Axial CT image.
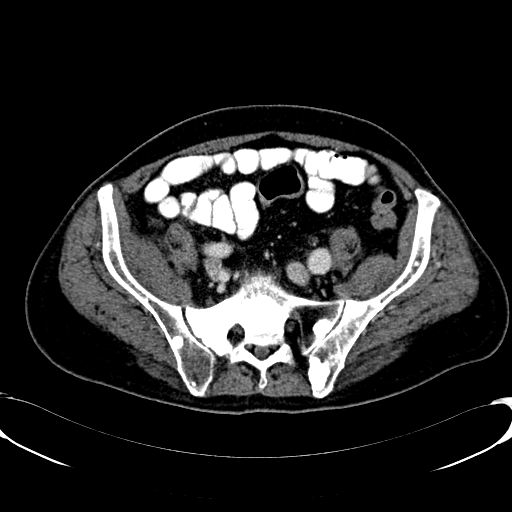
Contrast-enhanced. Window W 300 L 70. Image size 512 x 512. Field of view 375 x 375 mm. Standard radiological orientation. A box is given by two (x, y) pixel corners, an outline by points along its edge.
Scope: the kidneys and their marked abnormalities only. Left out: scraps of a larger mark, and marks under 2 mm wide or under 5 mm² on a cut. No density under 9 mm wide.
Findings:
This slice is about 9 cm below the level of the kidneys and shows no kidney.